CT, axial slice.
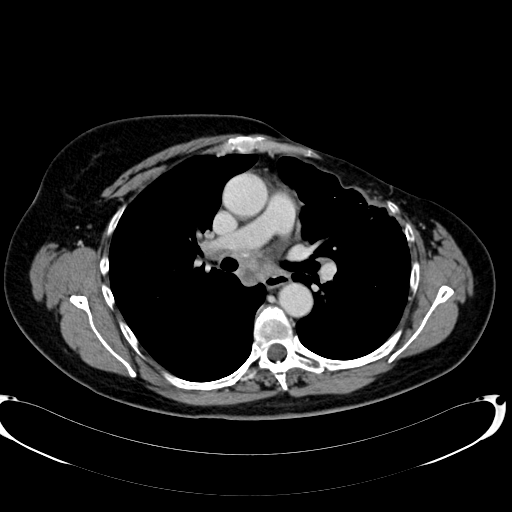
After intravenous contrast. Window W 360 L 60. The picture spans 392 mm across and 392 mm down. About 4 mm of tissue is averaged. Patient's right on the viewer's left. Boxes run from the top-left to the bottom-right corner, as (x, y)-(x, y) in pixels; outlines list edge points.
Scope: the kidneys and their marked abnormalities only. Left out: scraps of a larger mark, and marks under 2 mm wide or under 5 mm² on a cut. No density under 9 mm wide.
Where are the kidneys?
The slice lies above the level of the kidneys, by about 16 cm; no kidney tissue is cut.
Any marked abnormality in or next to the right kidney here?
No.
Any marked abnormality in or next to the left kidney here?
No.